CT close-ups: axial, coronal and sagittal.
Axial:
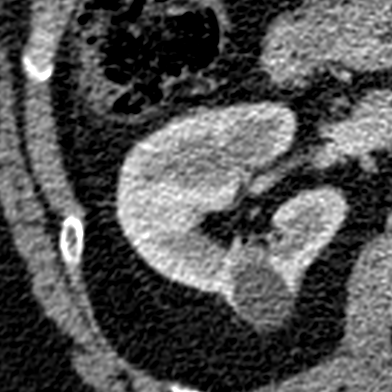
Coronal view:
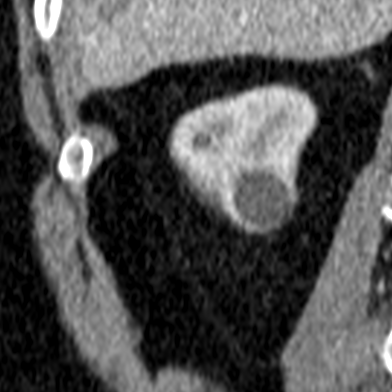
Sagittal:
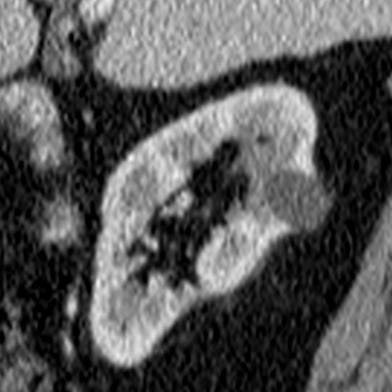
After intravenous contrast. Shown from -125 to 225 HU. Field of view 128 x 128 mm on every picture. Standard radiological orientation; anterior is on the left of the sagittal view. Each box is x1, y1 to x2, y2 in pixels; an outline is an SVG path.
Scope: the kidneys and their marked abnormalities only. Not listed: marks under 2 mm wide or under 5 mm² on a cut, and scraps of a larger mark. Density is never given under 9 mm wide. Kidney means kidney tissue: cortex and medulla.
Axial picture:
Right kidney tissue: in two parts, outline M258 102H270L285 106L294 115L297 123L294 133V143L283 154L265 163L249 167L245 171V177L238 184H221L217 187H212L199 197V205L204 208L199 217V232L215 245H218L226 251L229 250L237 243L245 246L244 250L238 251L231 258L236 264L231 270L230 279L228 281V284L233 286V300L231 301L210 291H202L191 286L182 285L179 280L174 277H168L153 265H150L141 256L140 252L132 244L123 229V221L117 211V185L123 179V165L132 150L139 143H142L164 126H170L179 120H185L188 114H194L197 111H203L207 108H226L231 105H252Z and outline M321 187H329L344 194L347 201V217L338 235L334 236L306 267V270L300 276V288L297 292H293L291 287L256 249L267 247L269 242L277 237V232L274 229V217L278 210L290 204L298 196Z, at the level of its mid portion.
The right kidney has an abnormality of 3.0 x 2.0 cm, posterior part, at x1=226 y1=246 x2=296 y2=337; average density 15 HU, darker than the nearby kidney tissue (about 105 HU).
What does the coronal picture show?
Right kidney tissue: outline M272 82H287L296 90L304 92L314 107L315 125L306 140V145L298 157L295 172V190H291L287 184L269 170L255 166L240 167L237 170L231 185V191L237 211L238 220L236 222L224 213L216 202L194 184L178 158L175 148V132L184 117L189 112L198 109L205 101L232 97Z.
Abnormality of the right kidney, lateral part, 0.7 x 0.6 cm, at x1=190 y1=130 x2=213 y2=150. 2.4 x 2.0 cm abnormality of the right kidney, medial part, at x1=229 y1=163 x2=295 y2=232.
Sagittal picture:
Right kidney tissue: outline M269 77L280 78L291 83L297 90L305 95L310 103L317 121V130L312 147V167L314 175H309L303 170L293 169L284 165H278L251 173L248 159L249 154L245 141L239 137L227 138L204 156L153 211L130 229L129 255L134 263L133 278L143 285L146 283L150 277L156 276L159 277L169 289L177 292H182L186 286H196L198 284V262L211 236L220 225L242 208L249 195L258 201L261 210L268 212L276 219L282 221L290 229V233L284 235L273 246L254 273L249 276L235 292L225 295L196 294L188 304L186 311L164 334L156 347L140 366L117 367L111 365L96 348L92 323L94 282L103 234L102 202L110 177L143 139L149 137L158 129L173 123L177 119L185 117L192 110L200 109L207 101L222 100L234 92L247 90L254 82H261Z.
2.8 x 1.9 cm abnormality of the right kidney, posterior part, at x1=249 y1=163 x2=335 y2=236.
Axial x1=226 y1=246 x2=296 y2=337, coronal x1=229 y1=163 x2=295 y2=232 and sagittal x1=249 y1=163 x2=335 y2=236 show the same abnormality: right kidney, posterior part, at the junction of the mid portion and upper pole, 22 x 28 x 23 mm (transverse x AP x craniocaudal).